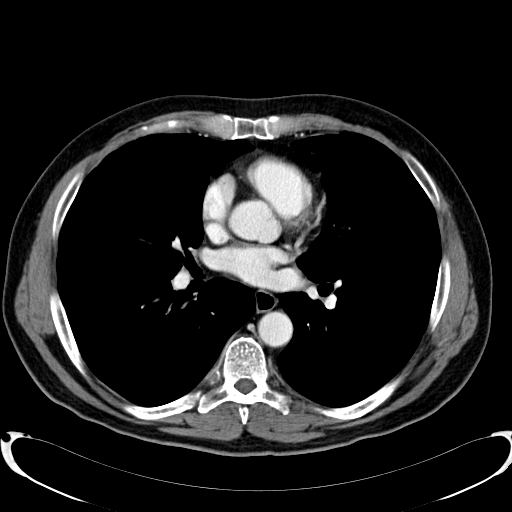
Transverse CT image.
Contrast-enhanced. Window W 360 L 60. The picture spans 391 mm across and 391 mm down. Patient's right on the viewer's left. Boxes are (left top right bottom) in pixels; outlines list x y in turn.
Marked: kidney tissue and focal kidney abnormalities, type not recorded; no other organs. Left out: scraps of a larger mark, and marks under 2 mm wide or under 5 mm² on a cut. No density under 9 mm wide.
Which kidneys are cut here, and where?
The slice lies above the level of the kidney, by about 15 cm; no kidney tissue is cut.
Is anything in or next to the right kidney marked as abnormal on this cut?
No.
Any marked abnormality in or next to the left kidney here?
No.